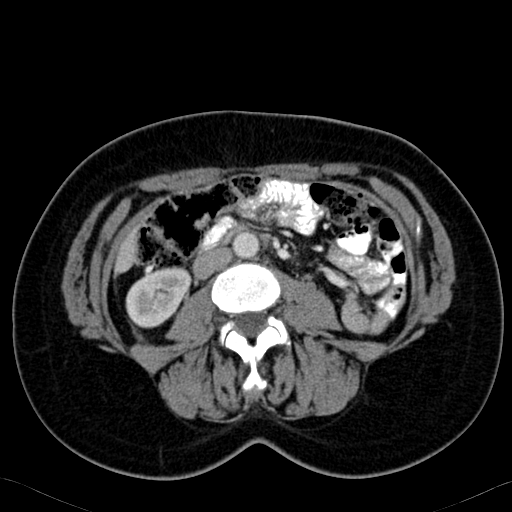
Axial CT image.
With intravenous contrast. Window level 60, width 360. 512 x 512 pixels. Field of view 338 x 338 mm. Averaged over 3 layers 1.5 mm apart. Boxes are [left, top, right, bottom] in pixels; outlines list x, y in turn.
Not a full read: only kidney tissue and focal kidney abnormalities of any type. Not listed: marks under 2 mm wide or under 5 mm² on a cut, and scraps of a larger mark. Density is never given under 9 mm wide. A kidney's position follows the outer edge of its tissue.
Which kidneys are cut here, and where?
Right kidney tissue: outline [163, 268, 181, 268, 185, 270, 190, 276, 191, 286, 181, 300, 177, 310, 165, 322, 159, 326, 144, 329, 136, 324, 128, 314, 126, 308, 126, 296, 129, 289, 138, 280], cut through its lower third. No left kidney on this image.
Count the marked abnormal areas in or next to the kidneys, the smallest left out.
None.
No focal abnormality is marked in the right kidney on this image.